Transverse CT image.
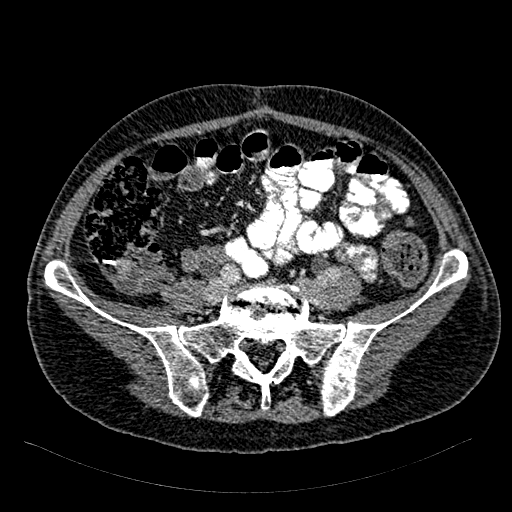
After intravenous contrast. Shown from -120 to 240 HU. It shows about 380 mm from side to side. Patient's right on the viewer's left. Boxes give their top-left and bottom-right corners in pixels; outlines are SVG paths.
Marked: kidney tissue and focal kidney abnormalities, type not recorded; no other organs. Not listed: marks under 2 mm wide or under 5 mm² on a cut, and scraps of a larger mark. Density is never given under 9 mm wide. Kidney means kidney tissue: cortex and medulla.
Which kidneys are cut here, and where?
No kidney is on this slice, which lies roughly 5 cm below the level of the kidneys.
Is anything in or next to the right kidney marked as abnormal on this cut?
No.
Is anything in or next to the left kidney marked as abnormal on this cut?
No.